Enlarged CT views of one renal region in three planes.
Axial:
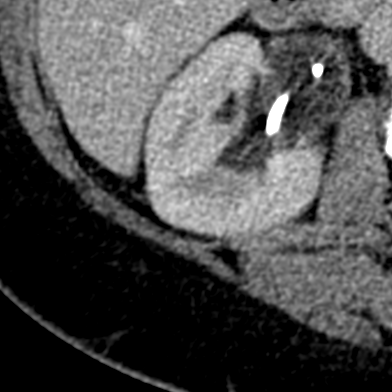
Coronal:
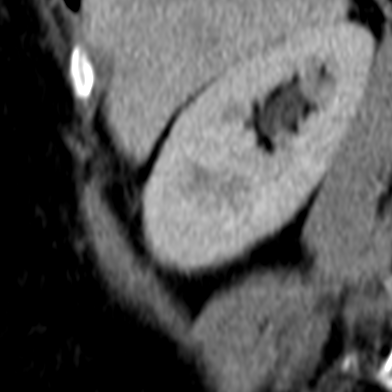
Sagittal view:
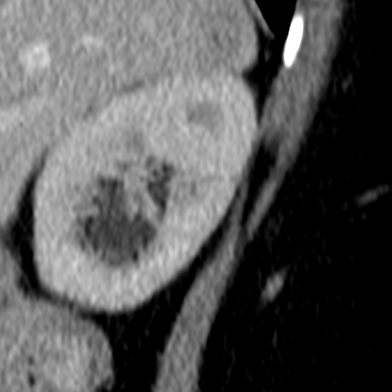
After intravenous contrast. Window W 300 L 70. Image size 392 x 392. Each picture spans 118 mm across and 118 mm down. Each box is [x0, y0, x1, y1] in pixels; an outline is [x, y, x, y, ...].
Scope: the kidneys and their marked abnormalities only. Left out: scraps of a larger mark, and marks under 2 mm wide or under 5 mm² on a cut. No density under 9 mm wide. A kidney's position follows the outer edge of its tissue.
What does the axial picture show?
Right kidney tissue: [143, 30, 326, 244], at the level of its mid portion.
No abnormality is recorded in the right kidney on this cut.
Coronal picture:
Right kidney tissue: [141, 14, 377, 272].
The right kidney shows no marked abnormality here.
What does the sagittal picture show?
The right renal parenchyma is at [30, 66, 260, 318].
No abnormality is recorded in the right kidney on this cut.